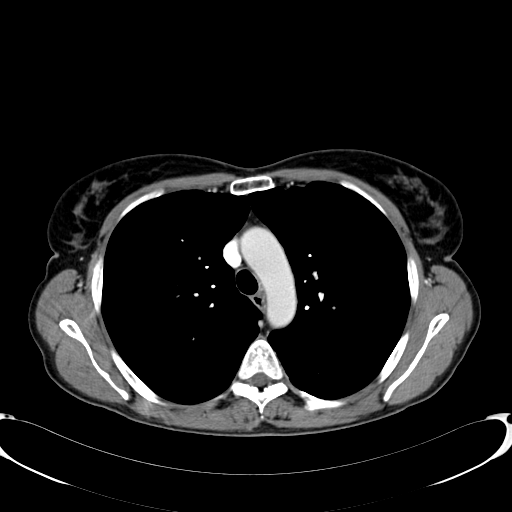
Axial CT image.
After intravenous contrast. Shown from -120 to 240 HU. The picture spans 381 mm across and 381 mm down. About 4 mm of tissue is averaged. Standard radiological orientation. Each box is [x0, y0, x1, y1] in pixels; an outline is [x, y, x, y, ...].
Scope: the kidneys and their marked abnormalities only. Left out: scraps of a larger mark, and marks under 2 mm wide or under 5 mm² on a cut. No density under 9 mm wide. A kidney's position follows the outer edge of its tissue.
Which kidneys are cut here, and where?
The slice lies above the level of the kidneys, by about 19 cm; no kidney tissue is cut.
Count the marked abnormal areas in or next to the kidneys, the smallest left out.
None.